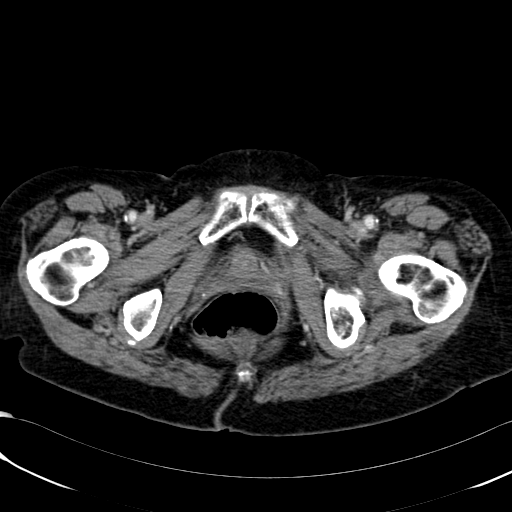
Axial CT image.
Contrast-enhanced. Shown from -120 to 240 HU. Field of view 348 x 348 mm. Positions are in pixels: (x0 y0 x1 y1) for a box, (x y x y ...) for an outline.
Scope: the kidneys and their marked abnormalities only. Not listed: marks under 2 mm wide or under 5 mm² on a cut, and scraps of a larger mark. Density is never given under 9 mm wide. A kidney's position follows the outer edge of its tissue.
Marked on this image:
No kidney is on this slice, which lies about 18 cm below the level of the kidneys.